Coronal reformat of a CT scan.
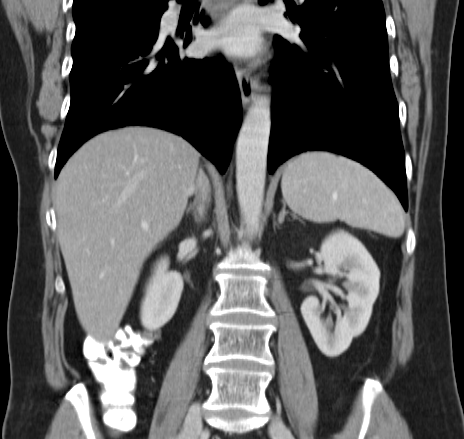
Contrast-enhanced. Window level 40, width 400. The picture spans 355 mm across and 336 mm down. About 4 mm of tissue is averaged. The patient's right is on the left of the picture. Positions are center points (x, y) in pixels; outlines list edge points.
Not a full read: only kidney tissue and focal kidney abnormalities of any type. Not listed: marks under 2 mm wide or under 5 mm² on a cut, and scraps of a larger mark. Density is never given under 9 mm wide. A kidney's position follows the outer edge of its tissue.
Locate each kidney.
Right kidney tissue: outline (165, 257) (168, 261) (168, 269) (178, 272) (182, 277) (183, 289) (175, 313) (172, 315) (172, 317) (160, 329) (156, 331) (150, 331) (146, 329) (141, 322) (141, 305) (154, 268) (158, 261). Left kidney tissue: outline (337, 232) (345, 232) (354, 237) (370, 253) (380, 271) (379, 294) (372, 307) (370, 320) (363, 333) (356, 337) (351, 342) (349, 348) (340, 356) (327, 357) (321, 352) (316, 345) (304, 321) (301, 308) (303, 301) (308, 296) (315, 296) (323, 306) (323, 313) (321, 316) (325, 320) (331, 322) (333, 326) (337, 322) (338, 316) (342, 315) (345, 312) (347, 305) (346, 272) (338, 267) (326, 267) (320, 255) (321, 246) (324, 241) (329, 236).
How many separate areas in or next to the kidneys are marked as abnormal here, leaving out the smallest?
None.
No focal abnormality is marked in either kidney on this image.